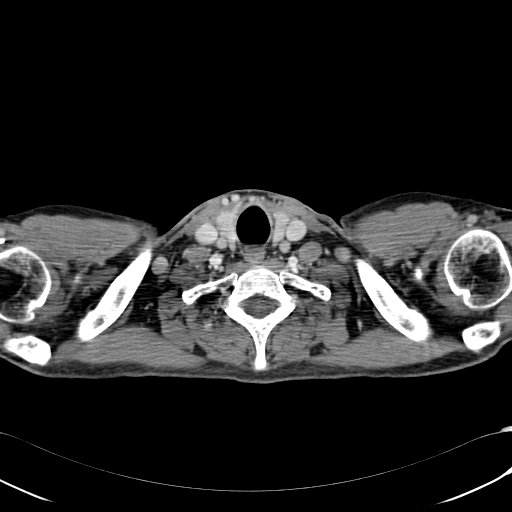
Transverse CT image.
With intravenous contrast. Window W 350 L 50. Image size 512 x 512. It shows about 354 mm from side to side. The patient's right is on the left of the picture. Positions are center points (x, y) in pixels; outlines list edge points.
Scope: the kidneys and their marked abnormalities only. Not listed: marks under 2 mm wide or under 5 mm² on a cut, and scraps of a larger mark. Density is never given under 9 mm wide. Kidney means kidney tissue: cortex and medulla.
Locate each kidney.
This slice is about 31 cm above the level of the kidneys and shows no kidney.
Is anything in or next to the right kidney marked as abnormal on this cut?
No.
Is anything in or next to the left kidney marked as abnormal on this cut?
No.